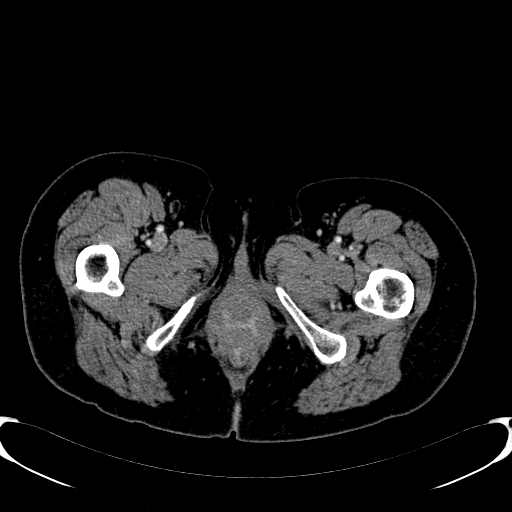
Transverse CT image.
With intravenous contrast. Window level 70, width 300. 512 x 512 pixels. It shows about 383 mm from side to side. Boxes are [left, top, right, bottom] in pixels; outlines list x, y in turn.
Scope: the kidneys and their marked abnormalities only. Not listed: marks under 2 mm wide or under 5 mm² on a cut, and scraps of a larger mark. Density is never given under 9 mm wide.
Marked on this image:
The slice lies below the level of the kidneys, by roughly 21 cm; no kidney tissue is cut.